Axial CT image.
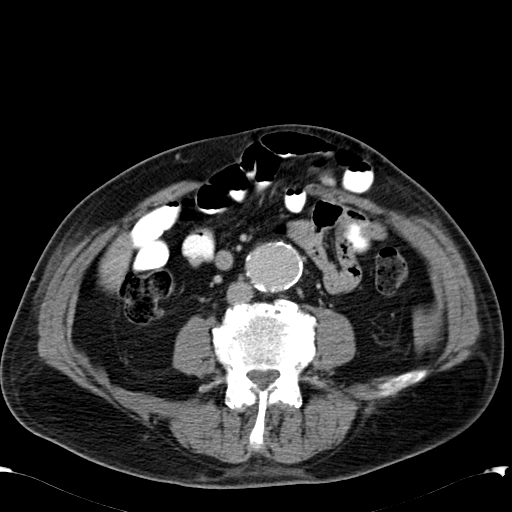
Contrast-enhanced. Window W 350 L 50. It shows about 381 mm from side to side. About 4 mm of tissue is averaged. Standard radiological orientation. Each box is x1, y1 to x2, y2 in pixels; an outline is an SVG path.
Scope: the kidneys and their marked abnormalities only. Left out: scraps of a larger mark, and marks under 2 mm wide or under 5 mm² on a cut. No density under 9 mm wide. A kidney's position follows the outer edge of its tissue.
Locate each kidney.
This slice is less than 3 cm below the level of the kidneys and shows no kidney.
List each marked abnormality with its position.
None.